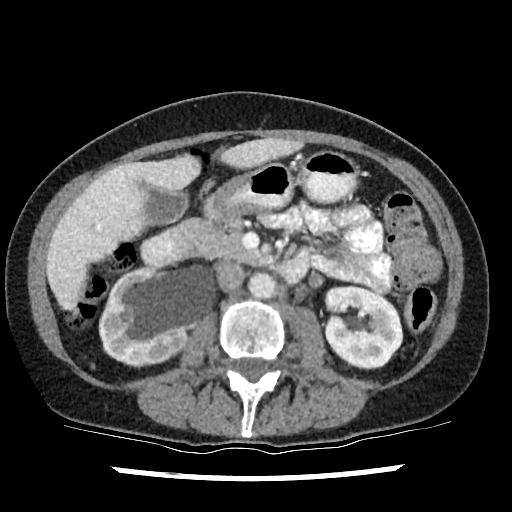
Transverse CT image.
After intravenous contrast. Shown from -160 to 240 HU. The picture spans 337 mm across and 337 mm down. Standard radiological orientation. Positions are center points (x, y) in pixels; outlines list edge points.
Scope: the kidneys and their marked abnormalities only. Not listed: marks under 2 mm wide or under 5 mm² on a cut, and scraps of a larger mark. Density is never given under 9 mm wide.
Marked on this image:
Right kidney tissue: outline (147, 267) (148, 269) (155, 270) (155, 277) (152, 280) (148, 281) (146, 284) (138, 284) (134, 288) (134, 290) (129, 294) (128, 298) (126, 298) (123, 302) (123, 303) (125, 304) (125, 321) (134, 321) (129, 332) (134, 336) (135, 339) (152, 339) (153, 337) (159, 336) (160, 334) (168, 333) (169, 331) (172, 331) (172, 333) (173, 331) (179, 330) (184, 331) (185, 333) (187, 333) (188, 336) (188, 345) (187, 348) (181, 354) (173, 357) (167, 362) (162, 363) (161, 365) (128, 366) (125, 363) (115, 360) (113, 357) (109, 356) (108, 353) (105, 351) (102, 337) (99, 334) (99, 323) (100, 319) (102, 318) (103, 311) (105, 310) (106, 305) (108, 304) (109, 293) (111, 292) (112, 287) (117, 283) (117, 281) (120, 278) (124, 277) (126, 273) (133, 272) (134, 270) (138, 269) (145, 269), at the level of its mid portion. Left kidney tissue: outline (342, 287) (360, 287) (361, 289) (378, 293) (379, 295) (387, 299) (398, 311) (398, 315) (400, 316) (401, 321) (401, 327) (403, 328) (403, 342) (401, 343) (400, 349) (393, 355) (392, 359) (387, 363) (387, 365) (375, 369) (357, 368) (356, 366) (349, 365) (341, 357) (337, 356) (336, 352) (331, 348) (330, 343) (328, 342) (326, 337) (326, 327) (328, 322) (333, 318) (342, 319) (343, 323) (348, 327) (348, 329) (352, 331) (359, 331) (360, 333) (360, 331) (366, 331) (367, 333) (370, 333) (372, 330) (372, 319) (368, 314) (366, 314) (363, 318) (360, 318) (360, 311) (351, 307) (347, 308) (346, 310) (331, 310) (327, 302) (328, 293) (331, 290) (341, 289).
No focal abnormality is marked in either kidney on this image.